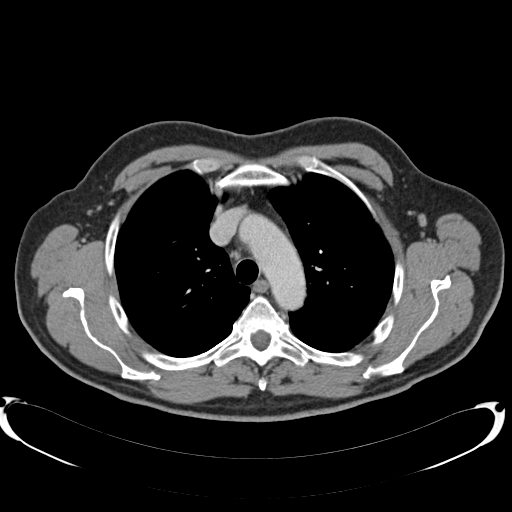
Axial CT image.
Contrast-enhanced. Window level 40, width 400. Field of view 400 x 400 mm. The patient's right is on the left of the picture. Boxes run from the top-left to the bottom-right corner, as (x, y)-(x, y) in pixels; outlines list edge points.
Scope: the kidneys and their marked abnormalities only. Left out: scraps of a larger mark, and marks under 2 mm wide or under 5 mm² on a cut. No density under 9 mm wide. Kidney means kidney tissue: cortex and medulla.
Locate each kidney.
The slice lies above the level of the kidneys, by about 18 cm; no kidney tissue is cut.
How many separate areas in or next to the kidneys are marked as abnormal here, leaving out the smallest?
None.